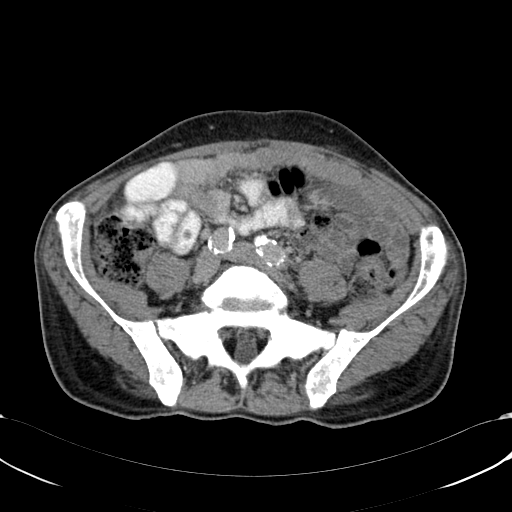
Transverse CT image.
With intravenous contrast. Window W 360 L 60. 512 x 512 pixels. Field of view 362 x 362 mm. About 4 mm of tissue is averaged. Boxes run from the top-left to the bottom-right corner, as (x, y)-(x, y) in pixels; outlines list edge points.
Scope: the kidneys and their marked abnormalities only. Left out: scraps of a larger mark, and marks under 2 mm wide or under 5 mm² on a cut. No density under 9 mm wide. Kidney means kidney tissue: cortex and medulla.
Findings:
The slice lies below the level of the kidneys, by about 5 cm; no kidney tissue is cut.